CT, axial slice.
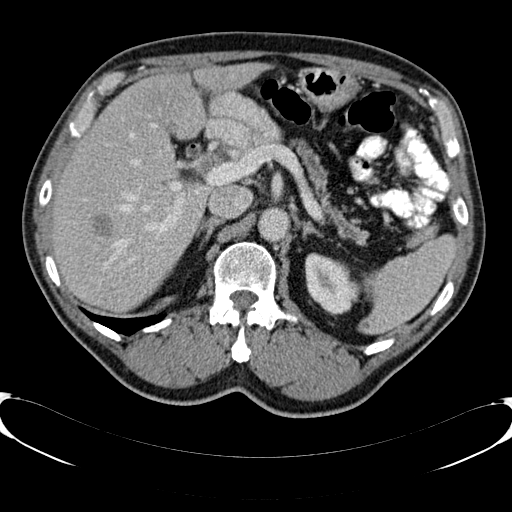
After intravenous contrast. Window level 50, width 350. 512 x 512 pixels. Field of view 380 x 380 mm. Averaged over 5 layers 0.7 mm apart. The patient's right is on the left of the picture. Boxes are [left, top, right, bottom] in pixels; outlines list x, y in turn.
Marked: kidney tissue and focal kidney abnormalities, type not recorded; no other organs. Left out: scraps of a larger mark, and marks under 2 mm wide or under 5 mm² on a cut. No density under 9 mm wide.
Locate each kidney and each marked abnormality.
This cut lies at the very end of the right kidney. Left kidney tissue: [303, 252, 356, 315], at the level of its upper third.
The left kidney shows no marked abnormality here.